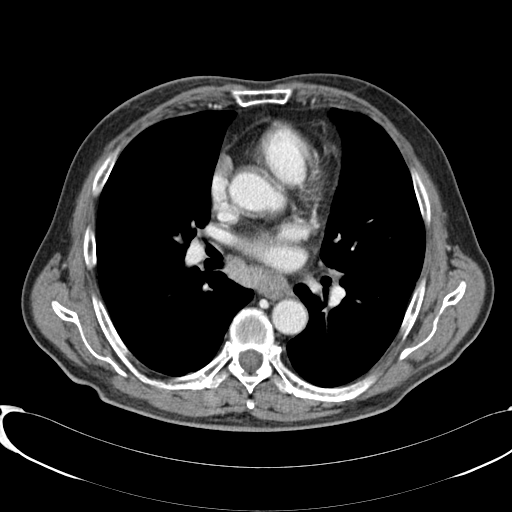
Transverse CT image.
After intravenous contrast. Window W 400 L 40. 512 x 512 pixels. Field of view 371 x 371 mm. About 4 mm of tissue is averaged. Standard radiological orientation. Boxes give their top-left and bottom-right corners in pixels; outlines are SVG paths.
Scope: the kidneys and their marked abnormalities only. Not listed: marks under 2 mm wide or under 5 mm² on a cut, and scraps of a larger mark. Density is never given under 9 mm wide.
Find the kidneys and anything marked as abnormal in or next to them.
The slice lies above the level of the kidneys, by about 12 cm; no kidney tissue is cut.